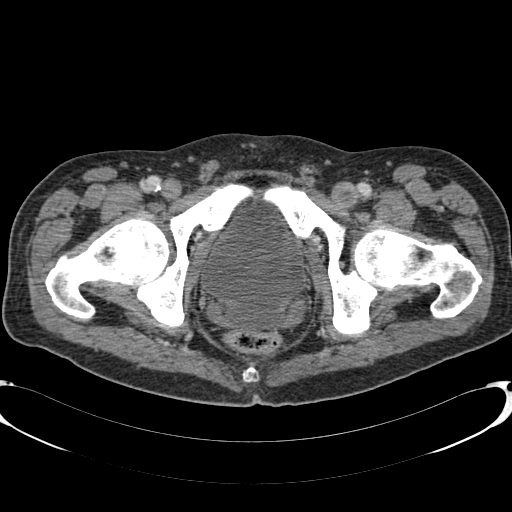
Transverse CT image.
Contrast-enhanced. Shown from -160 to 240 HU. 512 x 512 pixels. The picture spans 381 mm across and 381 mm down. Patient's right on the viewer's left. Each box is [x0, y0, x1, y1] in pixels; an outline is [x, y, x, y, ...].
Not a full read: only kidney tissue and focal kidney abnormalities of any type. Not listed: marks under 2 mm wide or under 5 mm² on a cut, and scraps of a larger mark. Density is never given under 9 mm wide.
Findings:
The slice lies below the level of the kidneys, by about 21 cm; no kidney tissue is cut.